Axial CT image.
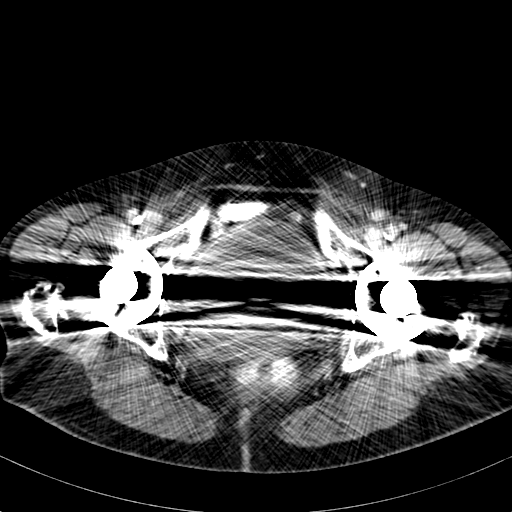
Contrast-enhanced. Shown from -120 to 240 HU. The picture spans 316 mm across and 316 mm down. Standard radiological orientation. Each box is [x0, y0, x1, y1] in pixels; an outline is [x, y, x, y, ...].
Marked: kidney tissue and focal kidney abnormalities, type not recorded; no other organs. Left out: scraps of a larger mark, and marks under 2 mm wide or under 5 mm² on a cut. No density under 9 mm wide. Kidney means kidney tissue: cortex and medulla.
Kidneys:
No kidney is on this slice, which lies about 18 cm below the level of the kidneys.